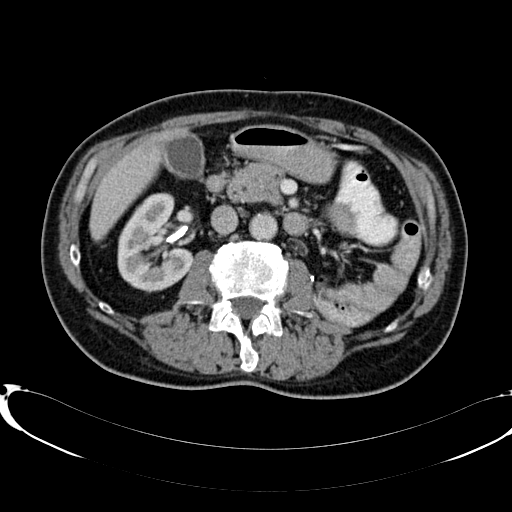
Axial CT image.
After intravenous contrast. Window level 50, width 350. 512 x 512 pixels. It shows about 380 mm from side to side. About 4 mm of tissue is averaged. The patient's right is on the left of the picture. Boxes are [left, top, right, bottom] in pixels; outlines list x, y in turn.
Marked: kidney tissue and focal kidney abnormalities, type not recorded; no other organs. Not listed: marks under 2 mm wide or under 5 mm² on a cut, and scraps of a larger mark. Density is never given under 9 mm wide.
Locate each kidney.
Right kidney tissue: outline [160, 193, 172, 195, 172, 197, 174, 198, 174, 210, 172, 211, 171, 216, 152, 235, 150, 245, 147, 248, 142, 249, 140, 253, 145, 260, 150, 261, 153, 265, 161, 265, 163, 261, 165, 261, 168, 258, 168, 255, 171, 251, 173, 251, 174, 249, 185, 249, 186, 251, 191, 253, 193, 257, 193, 263, 190, 266, 189, 271, 178, 282, 172, 284, 171, 286, 163, 288, 162, 290, 146, 291, 141, 290, 140, 288, 133, 287, 121, 275, 118, 268, 118, 242, 124, 226, 127, 224, 132, 214, 135, 212, 137, 206, 139, 206, 144, 199, 149, 197, 150, 195]. The left kidney is absent.
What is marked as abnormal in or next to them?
None to list on this cut.